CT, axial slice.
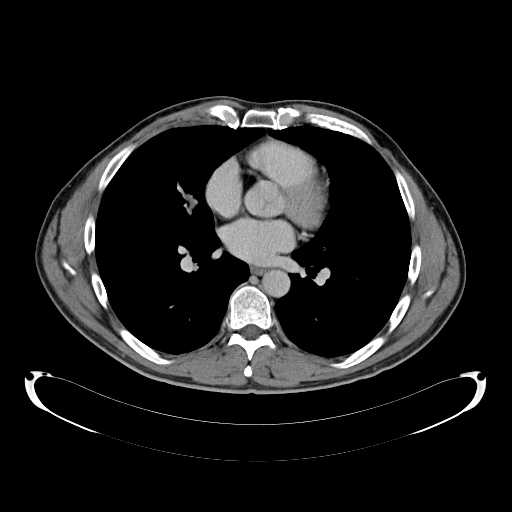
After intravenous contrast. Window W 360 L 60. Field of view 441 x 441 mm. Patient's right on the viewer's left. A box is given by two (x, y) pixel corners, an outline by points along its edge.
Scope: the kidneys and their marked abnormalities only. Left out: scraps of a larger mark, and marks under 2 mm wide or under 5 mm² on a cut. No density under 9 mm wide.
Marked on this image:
The slice lies above the level of the kidneys, by about 13 cm; no kidney tissue is cut.